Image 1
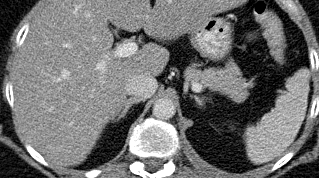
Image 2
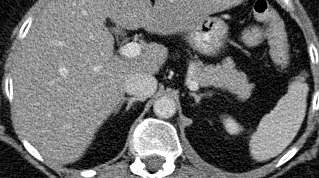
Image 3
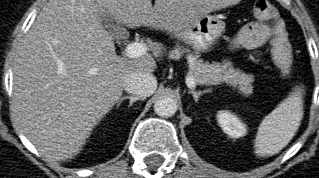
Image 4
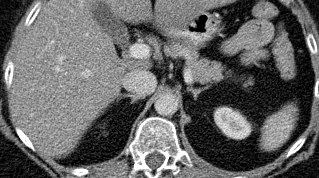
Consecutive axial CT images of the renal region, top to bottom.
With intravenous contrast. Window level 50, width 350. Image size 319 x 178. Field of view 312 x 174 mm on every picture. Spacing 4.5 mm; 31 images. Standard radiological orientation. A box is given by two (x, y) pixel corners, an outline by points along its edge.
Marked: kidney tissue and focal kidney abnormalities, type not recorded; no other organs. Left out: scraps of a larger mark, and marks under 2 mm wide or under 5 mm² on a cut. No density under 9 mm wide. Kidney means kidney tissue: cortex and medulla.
The left kidney comes into view on image 2. On image 4, left kidney (213, 106)-(253, 141). No focal abnormality is marked on images 1 to 4.
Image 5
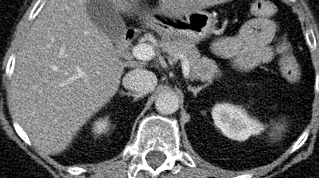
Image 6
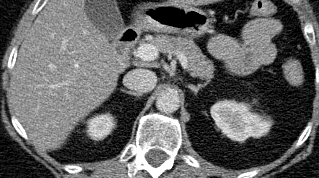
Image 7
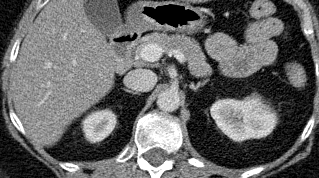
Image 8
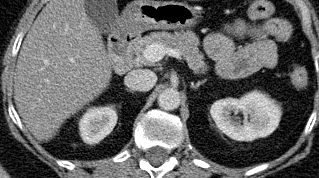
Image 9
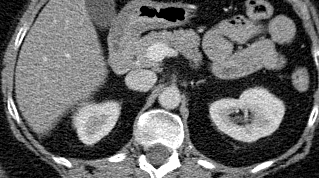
The right kidney comes into view on image 5. On image 5, right kidney (92, 117)-(110, 135) and left kidney (210, 102)-(264, 142). Images 5 to 9: no focal abnormality recorded.
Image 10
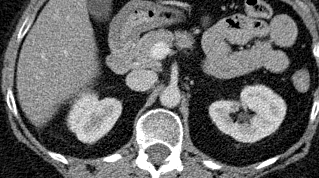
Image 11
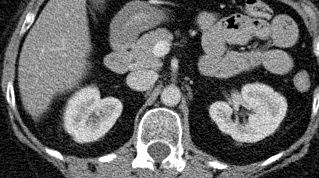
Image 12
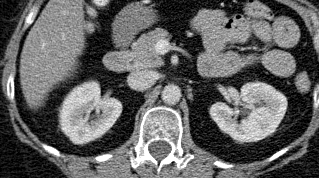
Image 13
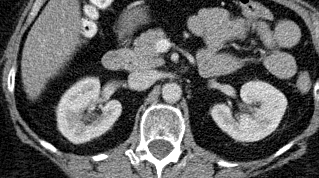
On image 10, right kidney (68, 94)-(124, 144) and left kidney (208, 84)-(288, 144). Images 10 to 13: no focal abnormality recorded.
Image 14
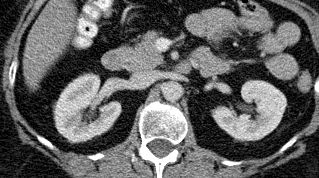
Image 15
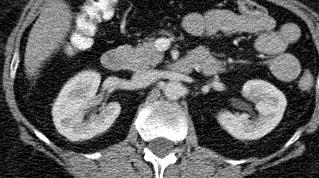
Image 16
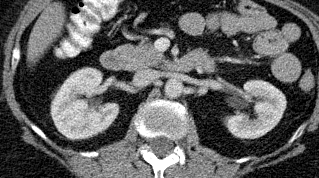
On image 15, right kidney (50, 69)-(122, 142) and left kidney (217, 78)-(288, 141). Images 14 to 16: no focal abnormality recorded.
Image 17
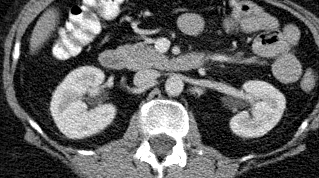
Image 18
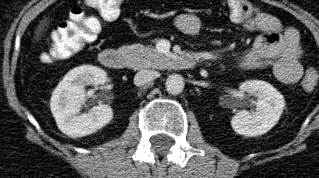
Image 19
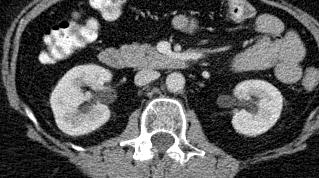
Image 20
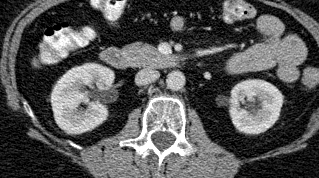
On image 18, right kidney (48, 63)-(114, 138) and left kidney (230, 78)-(286, 138). No focal abnormality is marked on images 17 to 20.
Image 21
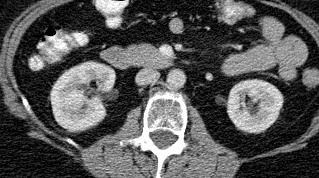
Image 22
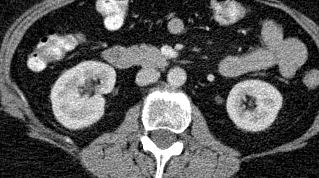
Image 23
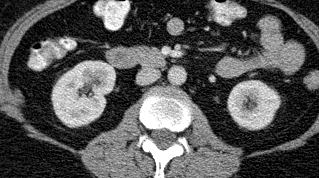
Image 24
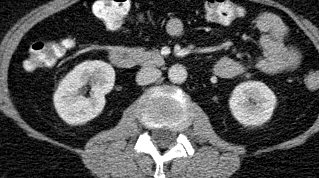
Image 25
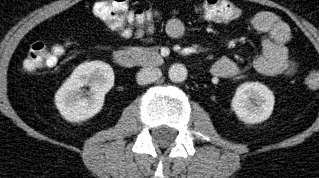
Image 25: right kidney (54, 59)-(116, 123) and left kidney (231, 81)-(277, 126). Images 21 to 25: no focal abnormality recorded.
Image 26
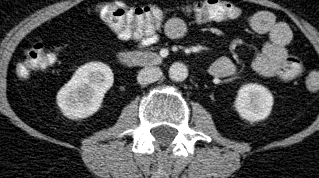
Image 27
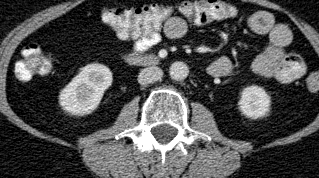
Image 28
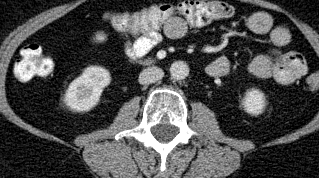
On image 27, right kidney (59, 62)-(114, 116) and left kidney (238, 85)-(273, 120). No focal abnormality is marked on images 26 to 28. The left kidney ends on image 28.
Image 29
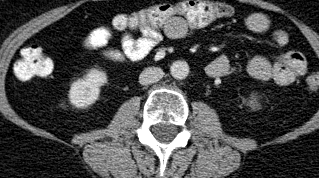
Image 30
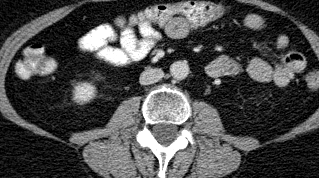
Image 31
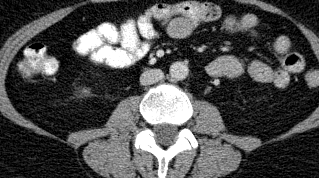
On image 30, right kidney (73, 81)-(97, 104). Images 29 to 31: no focal abnormality recorded. The right kidney ends on image 30.
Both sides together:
The right kidney measures about 12.5 cm from pole to pole (tissue volume about 220 mL), with no marked focal abnormalities.
The left kidney measures about 13 cm from pole to pole (tissue volume about 200 mL), with no marked focal abnormalities.